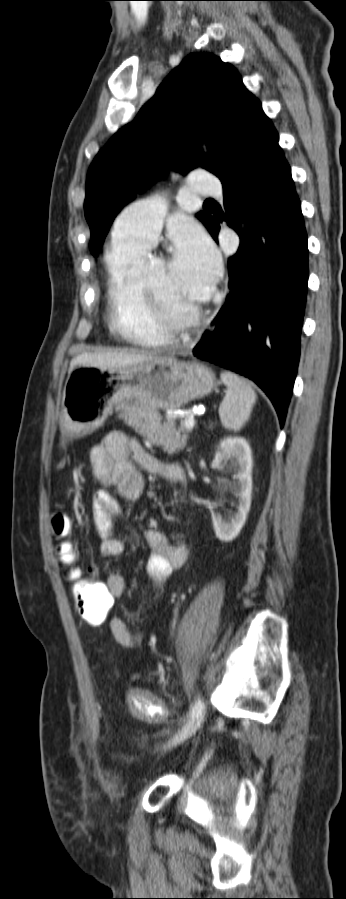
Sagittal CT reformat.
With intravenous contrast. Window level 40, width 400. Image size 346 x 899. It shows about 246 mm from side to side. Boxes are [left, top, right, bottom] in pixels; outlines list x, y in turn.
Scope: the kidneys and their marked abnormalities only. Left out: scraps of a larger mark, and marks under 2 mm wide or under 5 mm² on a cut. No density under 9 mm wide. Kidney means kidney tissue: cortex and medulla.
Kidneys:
Left kidney [209, 434, 254, 544].
No focal abnormality is recorded in the left kidney on this cut.